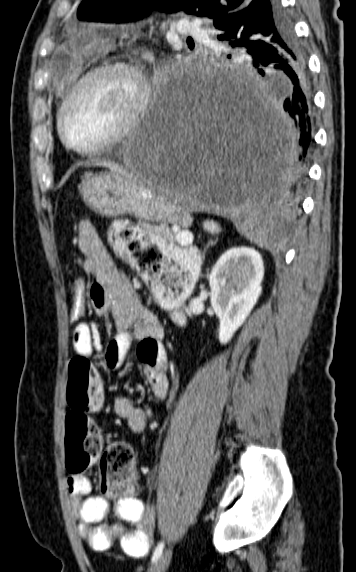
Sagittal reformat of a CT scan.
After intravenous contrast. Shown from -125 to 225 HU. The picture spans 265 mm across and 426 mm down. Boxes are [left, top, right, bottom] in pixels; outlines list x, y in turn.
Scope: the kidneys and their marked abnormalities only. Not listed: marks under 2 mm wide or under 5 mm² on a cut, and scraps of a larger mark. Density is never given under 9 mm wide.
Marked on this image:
Left kidney [208, 244, 266, 345].
The left kidney shows no marked focal lesion here.